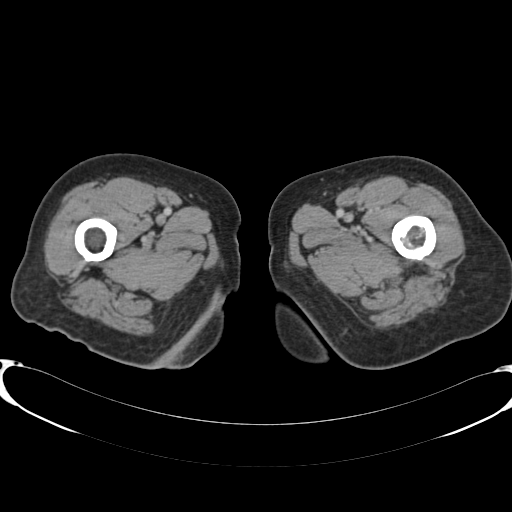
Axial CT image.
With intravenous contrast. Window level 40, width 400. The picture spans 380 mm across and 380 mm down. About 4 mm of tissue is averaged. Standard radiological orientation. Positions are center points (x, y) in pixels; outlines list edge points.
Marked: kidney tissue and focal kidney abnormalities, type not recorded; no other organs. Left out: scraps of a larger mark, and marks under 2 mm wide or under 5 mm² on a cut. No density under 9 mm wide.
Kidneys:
This slice is roughly 25 cm below the level of the kidneys and shows no kidney.